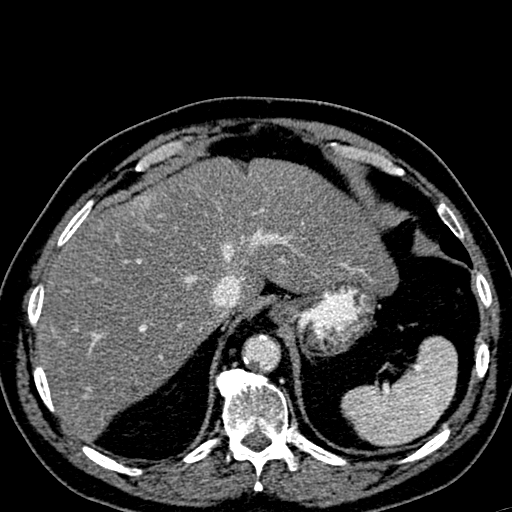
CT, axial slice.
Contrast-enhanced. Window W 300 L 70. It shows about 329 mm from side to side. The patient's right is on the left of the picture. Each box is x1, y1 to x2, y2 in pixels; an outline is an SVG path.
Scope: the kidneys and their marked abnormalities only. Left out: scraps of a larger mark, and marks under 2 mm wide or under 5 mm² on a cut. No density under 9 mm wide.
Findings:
No kidney is on this slice, which lies less than 3 cm above the level of the kidneys.